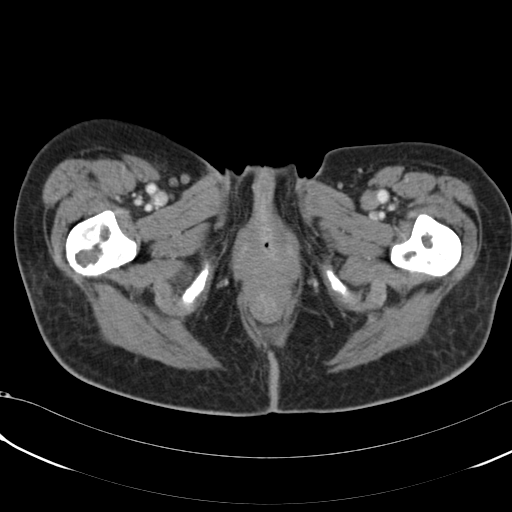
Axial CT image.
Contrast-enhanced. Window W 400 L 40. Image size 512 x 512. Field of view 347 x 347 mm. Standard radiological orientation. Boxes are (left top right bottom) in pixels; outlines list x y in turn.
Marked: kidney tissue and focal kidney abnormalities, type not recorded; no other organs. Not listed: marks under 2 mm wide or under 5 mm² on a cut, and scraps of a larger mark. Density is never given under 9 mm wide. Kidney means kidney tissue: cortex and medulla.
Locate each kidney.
The slice lies below the level of the kidneys, by roughly 20 cm; no kidney tissue is cut.
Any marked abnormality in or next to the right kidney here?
No.
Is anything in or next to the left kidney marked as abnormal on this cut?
No.